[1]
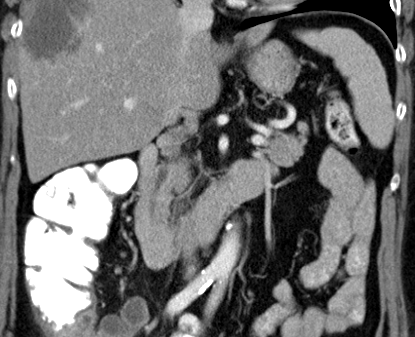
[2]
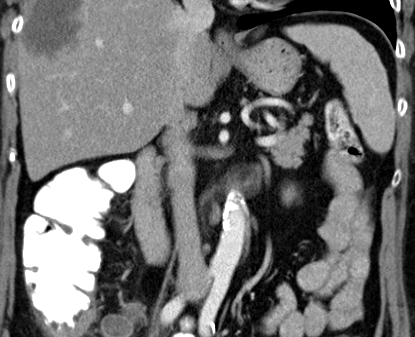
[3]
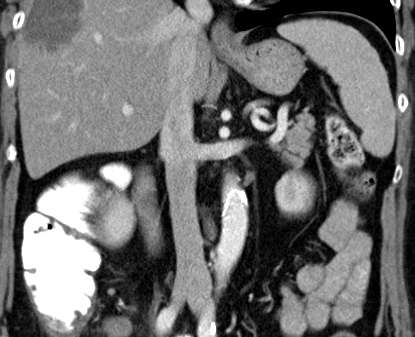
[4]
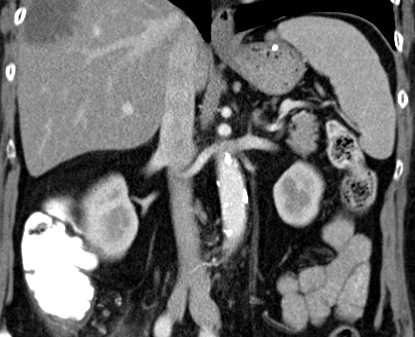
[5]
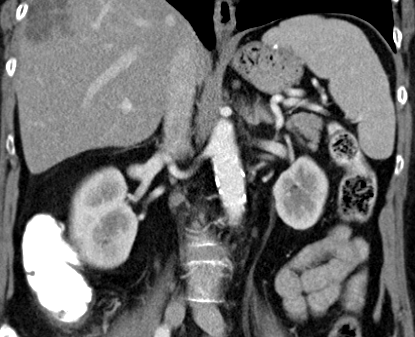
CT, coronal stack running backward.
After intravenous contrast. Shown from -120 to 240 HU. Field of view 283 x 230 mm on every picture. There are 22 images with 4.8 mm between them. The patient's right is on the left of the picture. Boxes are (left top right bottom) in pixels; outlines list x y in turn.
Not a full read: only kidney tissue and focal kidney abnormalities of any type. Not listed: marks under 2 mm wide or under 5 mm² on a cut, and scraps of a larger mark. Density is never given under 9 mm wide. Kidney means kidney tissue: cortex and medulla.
The left kidney comes into view on image 3. The right kidney comes into view on image 3. No focal abnormality is marked on images 1 to 5.
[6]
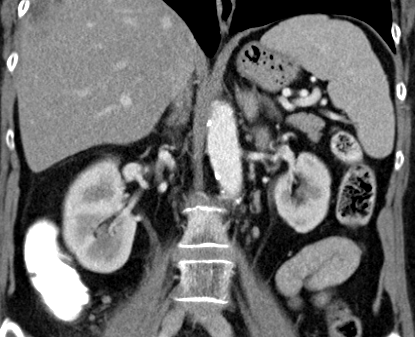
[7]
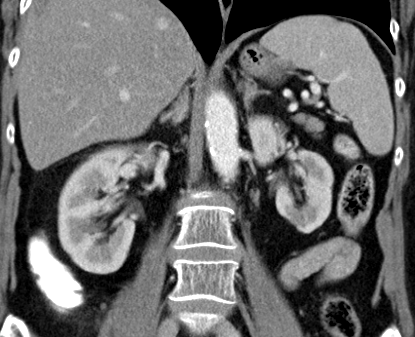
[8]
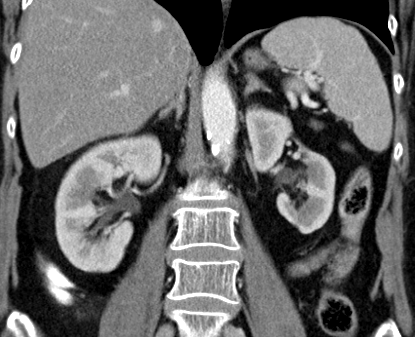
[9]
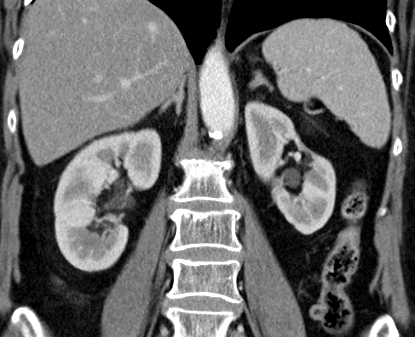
On image 6, right kidney (61 158 138 276).
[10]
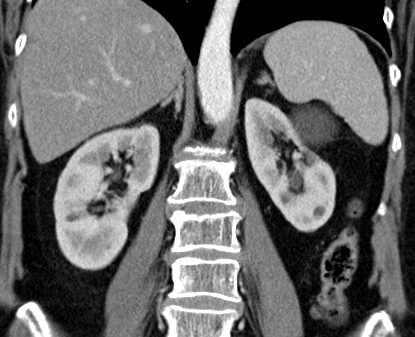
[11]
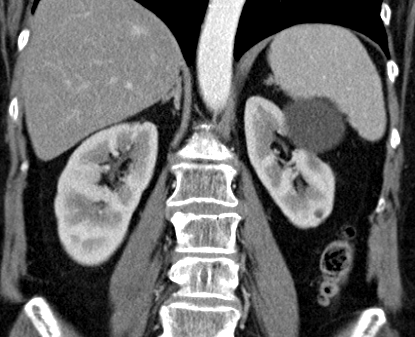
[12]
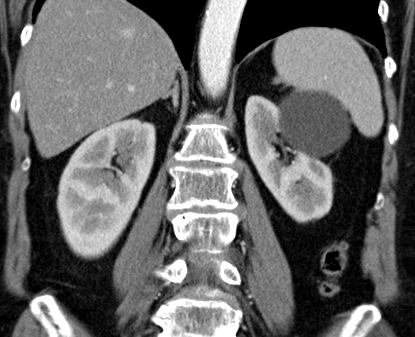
On image 10, right kidney (51 123 162 272) and left kidney outline (254 99 271 104 280 110 290 120 294 132 304 140 311 150 317 153 329 165 334 173 336 192 335 206 332 215 324 225 314 231 302 232 288 222 282 212 273 202 269 193 256 176 251 166 246 142 244 120 245 104). The right kidney has a focal abnormality of 9 x 5 mm, lateral part, at the junction of the lower third and middle third, on image 10 at (65 214 80 223). Focal abnormality of the left kidney, 7 x 6 mm, seen on image 10, (279 193 290 205). Focal abnormality of the left kidney, 8 x 7 mm, on images 10 to 11, widest on image 10 at (312 205 326 217). Another focal abnormality on the left continues beyond image 12.
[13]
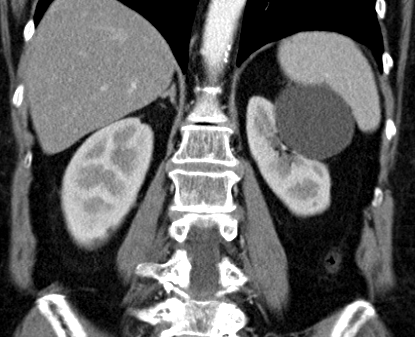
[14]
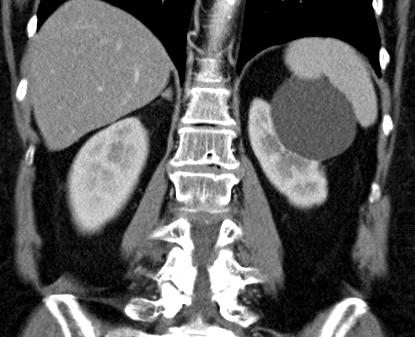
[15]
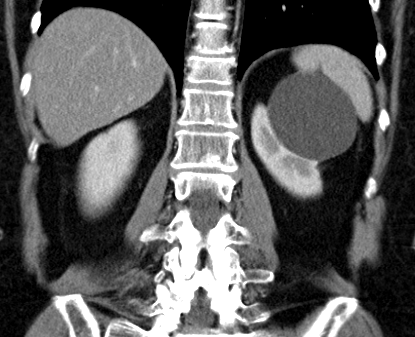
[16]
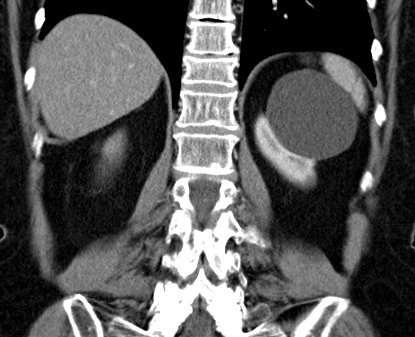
Image 13: right kidney (60 114 155 248) and left kidney outline (252 97 261 97 270 103 276 104 276 128 278 133 287 145 283 146 279 143 278 144 279 153 281 155 289 156 294 151 309 160 321 161 328 169 330 175 330 202 328 207 323 212 307 216 301 216 293 213 265 181 251 154 247 137 246 116 248 104). The left kidney has a focal abnormality of 5 x 5 mm, on image 13 at (312 201 317 207). Another focal abnormality on the left continues beyond image 16. The right kidney ends on image 16.
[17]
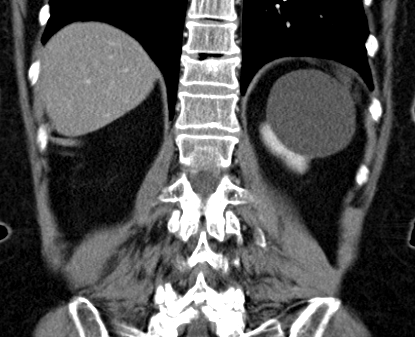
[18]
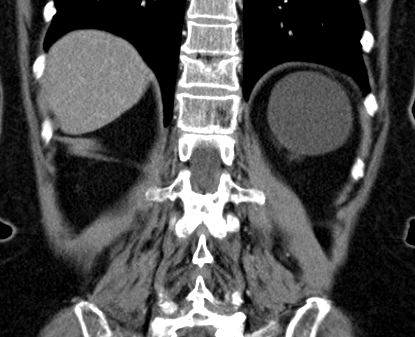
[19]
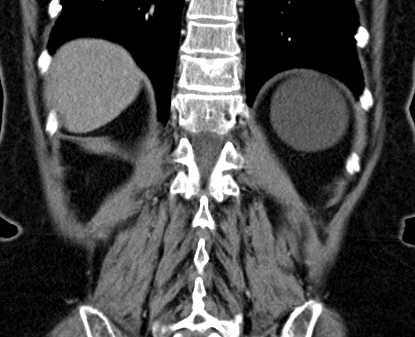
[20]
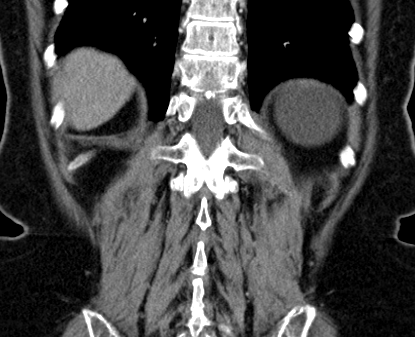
The left kidney shows a focal abnormality that goes on past image 20. Left kidney: last seen on image 17.
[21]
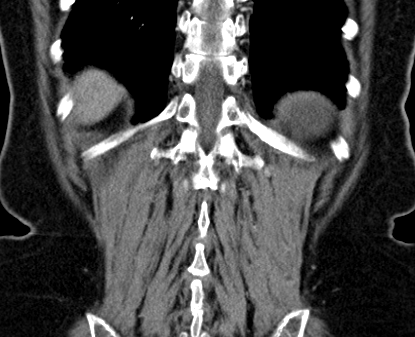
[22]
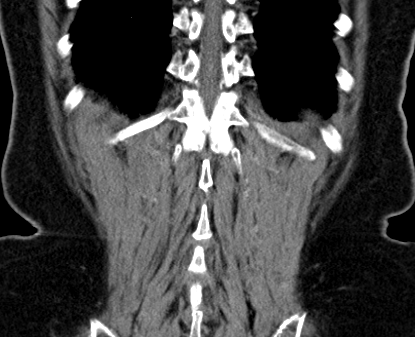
66 x 56 mm focal abnormality of the left kidney, seen from image 10 to 21; on image 16 it is at outline (303 69 313 69 325 73 334 80 352 99 355 111 356 132 349 148 339 154 323 160 304 158 288 151 274 136 267 121 266 111 268 100 275 83 286 74); about 10 HU inside, close to water in density, hypodense to the adjacent parenchyma (130 HU).
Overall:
Right kidney: about 11.5 cm long, about 180 mL of kidney tissue, one marked focal abnormality seen on these images.
Left kidney: about 120 mL of kidney tissue, four marked focal abnormalities seen on these images.